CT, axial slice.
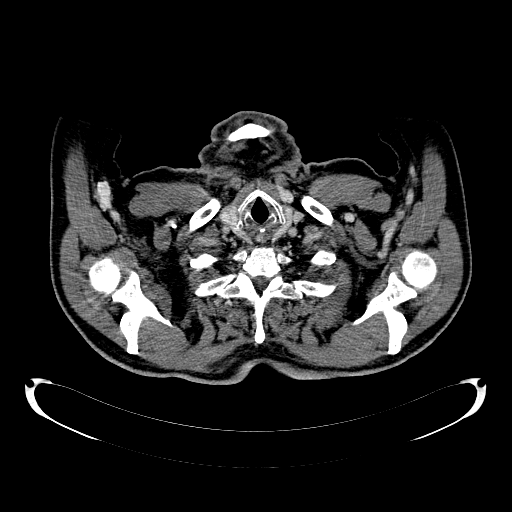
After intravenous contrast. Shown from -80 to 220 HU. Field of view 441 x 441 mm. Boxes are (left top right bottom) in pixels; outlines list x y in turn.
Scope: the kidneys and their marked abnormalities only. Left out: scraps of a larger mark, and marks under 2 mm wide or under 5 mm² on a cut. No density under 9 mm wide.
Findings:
No kidney is on this slice, which lies about 27 cm above the level of the kidneys.